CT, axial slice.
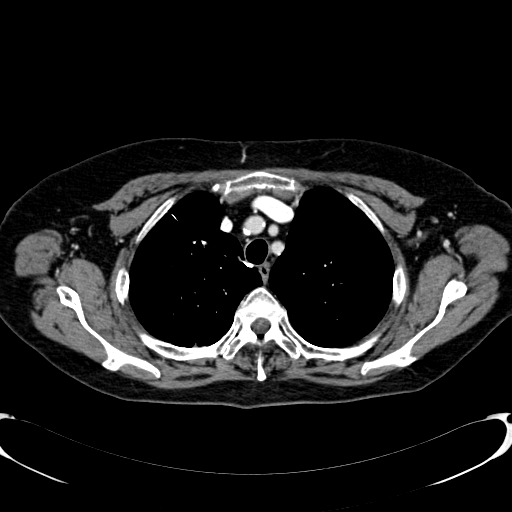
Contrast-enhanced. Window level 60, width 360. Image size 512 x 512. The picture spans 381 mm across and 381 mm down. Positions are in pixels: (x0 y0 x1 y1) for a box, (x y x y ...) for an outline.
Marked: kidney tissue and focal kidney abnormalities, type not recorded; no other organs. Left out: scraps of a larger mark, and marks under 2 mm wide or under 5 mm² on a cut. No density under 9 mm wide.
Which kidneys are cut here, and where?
No kidney is on this slice, which lies about 22 cm above the level of the kidney.
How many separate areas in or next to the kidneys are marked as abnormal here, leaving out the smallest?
None.